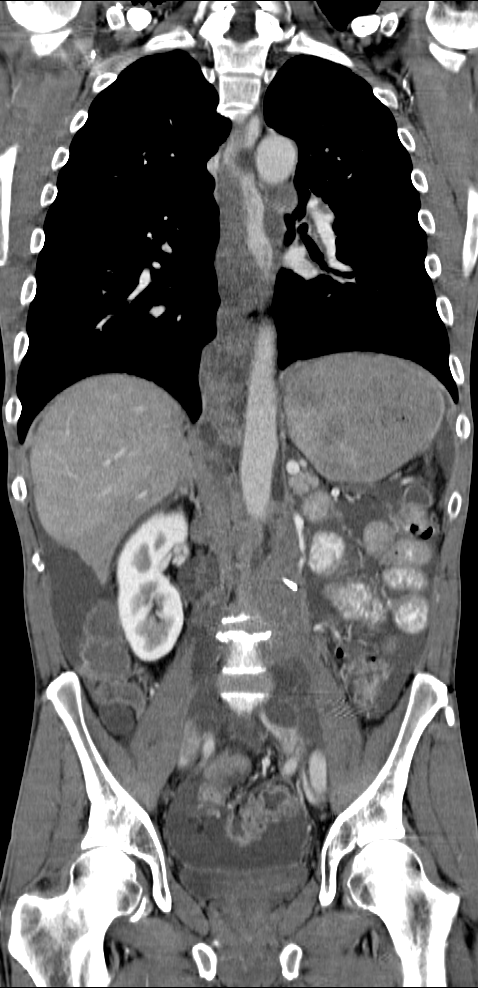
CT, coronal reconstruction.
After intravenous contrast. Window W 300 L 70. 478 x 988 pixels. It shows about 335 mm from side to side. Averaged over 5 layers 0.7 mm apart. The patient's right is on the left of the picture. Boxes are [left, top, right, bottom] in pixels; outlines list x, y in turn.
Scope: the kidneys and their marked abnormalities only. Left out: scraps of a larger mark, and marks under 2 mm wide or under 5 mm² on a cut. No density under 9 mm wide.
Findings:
Right kidney [116, 513, 188, 664]. The left kidney is not seen on this cut.
No focal abnormality is marked in the right kidney on this image.